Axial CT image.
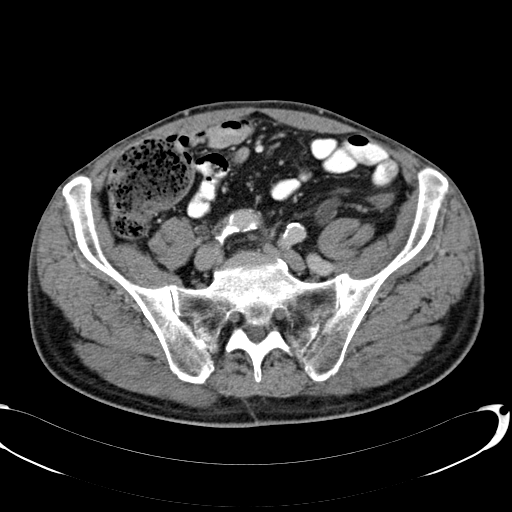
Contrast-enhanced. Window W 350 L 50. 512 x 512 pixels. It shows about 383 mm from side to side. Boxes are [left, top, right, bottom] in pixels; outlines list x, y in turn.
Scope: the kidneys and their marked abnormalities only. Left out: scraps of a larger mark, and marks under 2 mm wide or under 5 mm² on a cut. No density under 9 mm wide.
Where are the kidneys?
The slice lies below the level of the kidneys, by less than 3 cm; no kidney tissue is cut.
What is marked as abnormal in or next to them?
None.